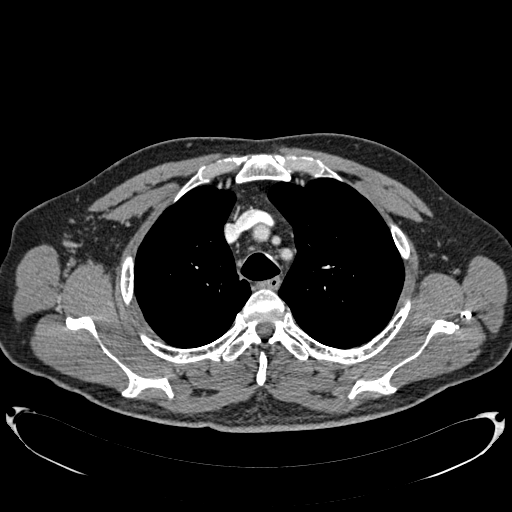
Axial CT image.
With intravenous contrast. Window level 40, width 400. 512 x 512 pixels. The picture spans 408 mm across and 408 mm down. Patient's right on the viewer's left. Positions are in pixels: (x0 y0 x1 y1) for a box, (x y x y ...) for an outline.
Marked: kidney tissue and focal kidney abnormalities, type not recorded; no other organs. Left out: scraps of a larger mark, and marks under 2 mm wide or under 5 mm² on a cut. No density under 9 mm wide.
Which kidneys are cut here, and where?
No kidney is on this slice, which lies roughly 25 cm above the level of the kidneys.
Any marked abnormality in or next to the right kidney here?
No.
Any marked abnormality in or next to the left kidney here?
No.